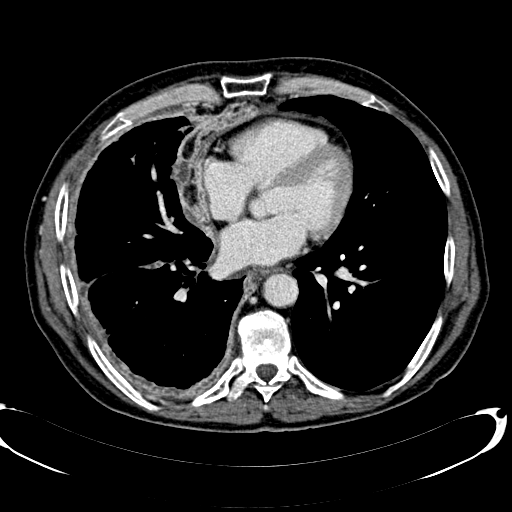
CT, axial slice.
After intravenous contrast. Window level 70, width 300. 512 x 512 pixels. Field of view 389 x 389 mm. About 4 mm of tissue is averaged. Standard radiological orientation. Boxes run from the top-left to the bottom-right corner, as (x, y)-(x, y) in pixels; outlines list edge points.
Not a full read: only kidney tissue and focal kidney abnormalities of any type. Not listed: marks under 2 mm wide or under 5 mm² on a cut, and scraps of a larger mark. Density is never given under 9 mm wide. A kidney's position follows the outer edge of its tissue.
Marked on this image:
The slice lies above the level of the kidney, by roughly 10 cm; no kidney tissue is cut.